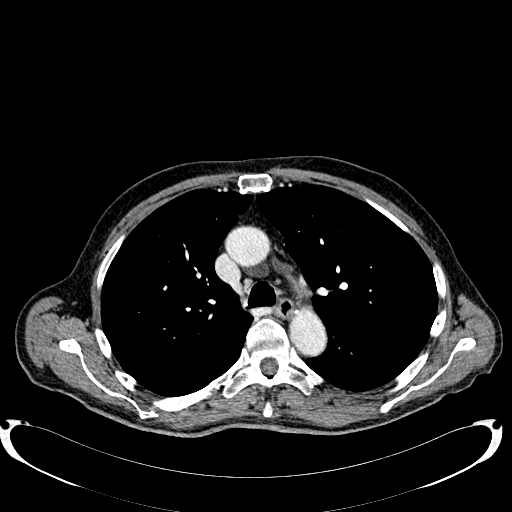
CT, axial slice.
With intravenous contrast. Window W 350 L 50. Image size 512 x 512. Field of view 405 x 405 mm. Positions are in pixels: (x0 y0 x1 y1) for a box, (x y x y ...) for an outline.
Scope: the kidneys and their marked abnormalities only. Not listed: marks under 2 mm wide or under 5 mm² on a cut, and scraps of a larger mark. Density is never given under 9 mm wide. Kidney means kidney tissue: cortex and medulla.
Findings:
No kidney is on this slice, which lies roughly 20 cm above the level of the kidney.